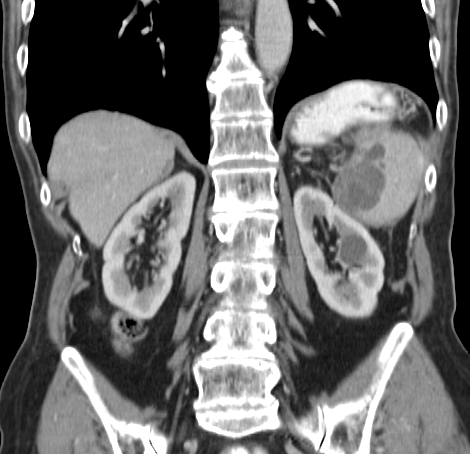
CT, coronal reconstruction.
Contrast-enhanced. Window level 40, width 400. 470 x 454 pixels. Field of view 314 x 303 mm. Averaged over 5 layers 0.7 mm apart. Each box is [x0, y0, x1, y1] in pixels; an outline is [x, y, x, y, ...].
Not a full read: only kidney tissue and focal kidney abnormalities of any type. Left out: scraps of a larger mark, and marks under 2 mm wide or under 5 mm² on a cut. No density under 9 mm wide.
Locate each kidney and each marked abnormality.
The right renal parenchyma is at [100, 170, 198, 323]. Left kidney [292, 183, 387, 321].
The left kidney has an abnormality of 22 x 19 mm, mid portion, at [339, 233, 368, 266]; average density 20 HU, close to water in density, darker than the nearby kidney tissue (about 105 HU).
No focal abnormality is marked in the right kidney on this image.